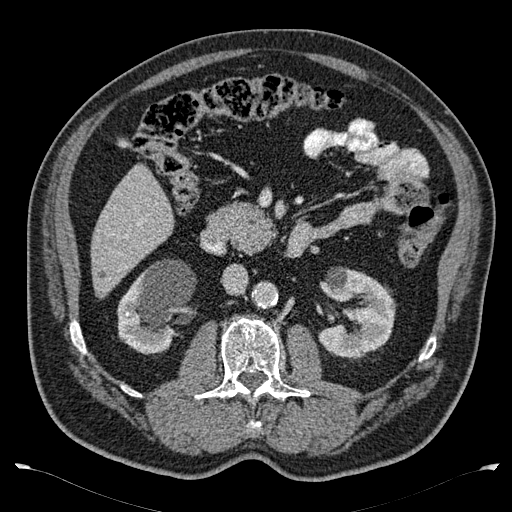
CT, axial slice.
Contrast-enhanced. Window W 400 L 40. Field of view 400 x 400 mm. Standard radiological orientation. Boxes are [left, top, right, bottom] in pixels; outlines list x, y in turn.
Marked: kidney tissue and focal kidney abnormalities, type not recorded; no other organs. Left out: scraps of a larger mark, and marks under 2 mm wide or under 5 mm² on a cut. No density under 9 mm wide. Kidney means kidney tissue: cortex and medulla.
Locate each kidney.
Right kidney tissue: outline [146, 269, 148, 270, 144, 277, 143, 288, 137, 302, 136, 310, 138, 316, 141, 319, 139, 324, 142, 328, 149, 331, 167, 330, 169, 332, 170, 345, 166, 350, 160, 353, 143, 353, 132, 347, 121, 338, 120, 335, 118, 336, 119, 302, 121, 302, 121, 300, 123, 299, 135, 280]. Left kidney tissue: outline [347, 269, 360, 272, 376, 280, 387, 290, 395, 303, 391, 305, 390, 308, 392, 310, 396, 309, 392, 334, 388, 341, 382, 347, 374, 351, 365, 353, 362, 350, 360, 352, 361, 357, 352, 356, 351, 358, 341, 357, 333, 354, 325, 348, 319, 338, 320, 333, 324, 329, 343, 326, 349, 334, 351, 334, 358, 327, 356, 318, 361, 315, 361, 310, 366, 306, 364, 296, 359, 294, 351, 298, 349, 294, 343, 292, 346, 292, 346, 291, 334, 291, 335, 288, 342, 287, 347, 281], cut through its interpolar region.
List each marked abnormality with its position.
Focal lesion of the right kidney, anteromedial part, 5.6 x 4.0 cm, outline [169, 259, 182, 261, 190, 267, 195, 275, 195, 288, 192, 297, 189, 301, 183, 307, 174, 310, 170, 319, 166, 323, 161, 326, 152, 326, 143, 322, 138, 317, 136, 311, 137, 301, 143, 287, 144, 276, 148, 269, 157, 262]; about 10 HU inside, near water density.
Focal lesion of the left kidney, anteromedial part, 2.0 x 1.7 cm, at [324, 266, 349, 290]; mean about 10 HU, near water density, hypodense to the adjacent parenchyma (115 HU).
0.6 x 0.2 cm focal lesion of the left kidney, posterior part, at [350, 355, 360, 360].
Focal lesion of the left kidney, posterior part, 0.5 x 0.4 cm, at [359, 349, 366, 358].
Left renal focal lesion, at [389, 303, 397, 311]; seen only at its margin on this cut.